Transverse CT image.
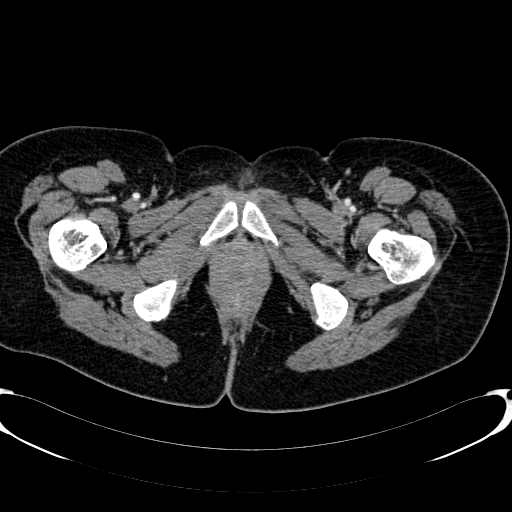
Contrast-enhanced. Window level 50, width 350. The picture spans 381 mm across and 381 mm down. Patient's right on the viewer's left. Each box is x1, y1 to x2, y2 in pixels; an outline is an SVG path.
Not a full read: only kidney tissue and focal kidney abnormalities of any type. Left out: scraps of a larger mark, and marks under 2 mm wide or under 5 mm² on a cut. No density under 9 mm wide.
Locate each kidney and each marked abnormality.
This slice is about 20 cm below the level of the kidneys and shows no kidney.